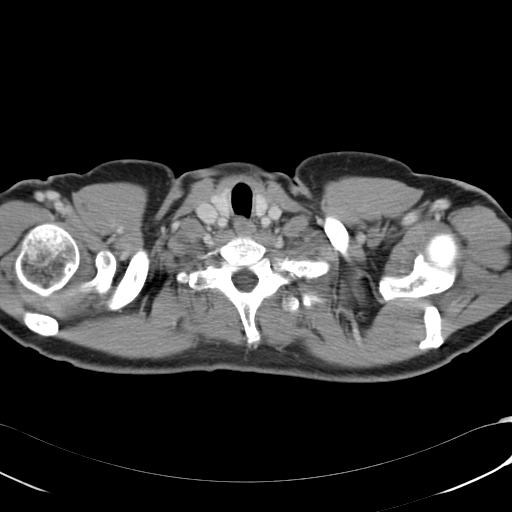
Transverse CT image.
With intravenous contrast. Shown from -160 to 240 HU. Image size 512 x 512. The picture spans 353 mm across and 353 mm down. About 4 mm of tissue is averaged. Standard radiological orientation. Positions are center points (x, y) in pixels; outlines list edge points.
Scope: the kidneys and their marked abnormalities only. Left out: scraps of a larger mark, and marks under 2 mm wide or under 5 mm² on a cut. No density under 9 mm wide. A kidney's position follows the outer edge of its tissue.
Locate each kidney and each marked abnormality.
This slice is roughly 27 cm above the level of the kidneys and shows no kidney.